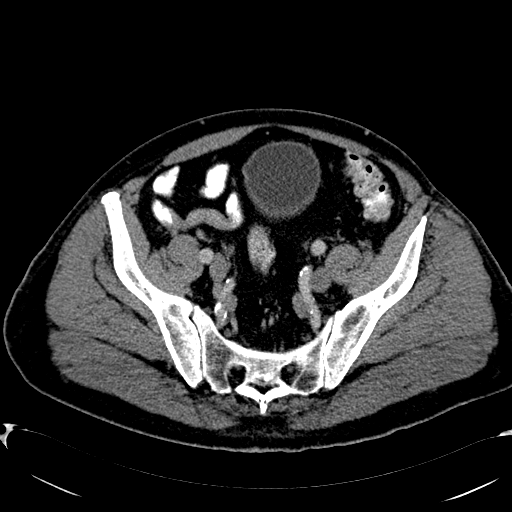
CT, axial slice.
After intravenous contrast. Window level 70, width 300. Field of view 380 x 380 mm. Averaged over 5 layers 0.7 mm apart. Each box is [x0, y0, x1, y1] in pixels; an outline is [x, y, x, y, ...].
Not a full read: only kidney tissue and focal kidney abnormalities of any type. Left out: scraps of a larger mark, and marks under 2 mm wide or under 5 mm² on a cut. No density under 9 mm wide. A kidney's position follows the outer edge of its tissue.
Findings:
The slice lies below the level of the kidney, by about 11 cm; no kidney tissue is cut.